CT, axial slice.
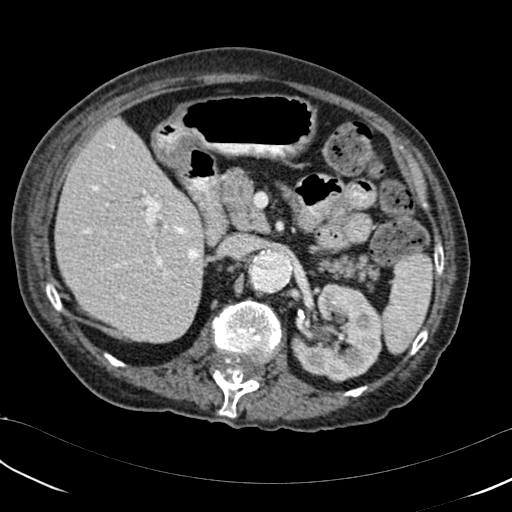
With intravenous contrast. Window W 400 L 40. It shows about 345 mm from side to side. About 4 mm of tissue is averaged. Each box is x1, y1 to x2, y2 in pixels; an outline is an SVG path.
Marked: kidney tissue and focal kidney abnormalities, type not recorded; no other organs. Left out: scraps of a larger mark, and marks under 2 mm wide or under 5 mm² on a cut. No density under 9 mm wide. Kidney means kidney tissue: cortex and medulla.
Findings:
The right kidney is absent. Left kidney x1=290 y1=283 x2=383 y2=383, at the level of its middle third.
No focal abnormality is marked in the left kidney on this image.